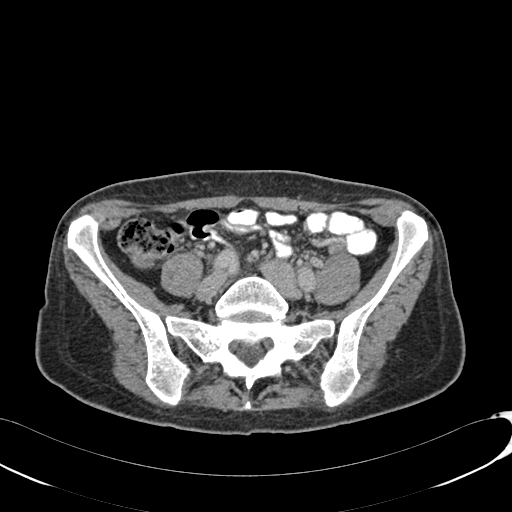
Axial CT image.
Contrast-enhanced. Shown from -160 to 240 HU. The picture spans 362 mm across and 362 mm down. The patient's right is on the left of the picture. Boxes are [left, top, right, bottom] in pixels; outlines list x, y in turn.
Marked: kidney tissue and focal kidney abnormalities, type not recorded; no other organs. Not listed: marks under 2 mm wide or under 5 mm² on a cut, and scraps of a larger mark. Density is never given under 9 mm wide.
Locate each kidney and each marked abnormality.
The slice lies below the level of the kidneys, by roughly 8 cm; no kidney tissue is cut.